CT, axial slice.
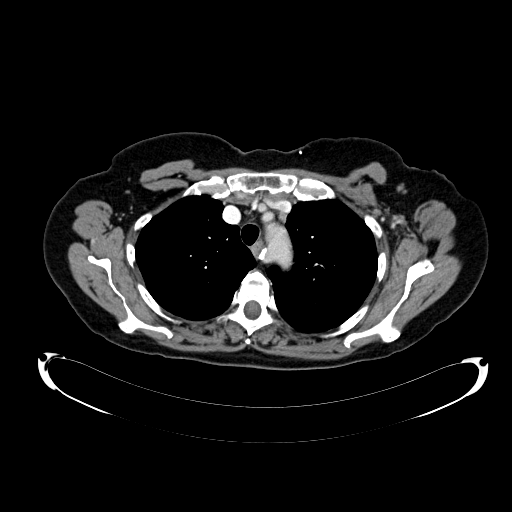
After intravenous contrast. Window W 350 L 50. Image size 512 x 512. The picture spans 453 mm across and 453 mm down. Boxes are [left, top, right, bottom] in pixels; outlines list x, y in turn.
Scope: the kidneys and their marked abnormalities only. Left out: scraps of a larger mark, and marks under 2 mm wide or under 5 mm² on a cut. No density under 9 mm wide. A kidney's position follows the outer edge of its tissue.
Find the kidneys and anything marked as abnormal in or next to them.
No kidney is on this slice, which lies about 21 cm above the level of the kidneys.